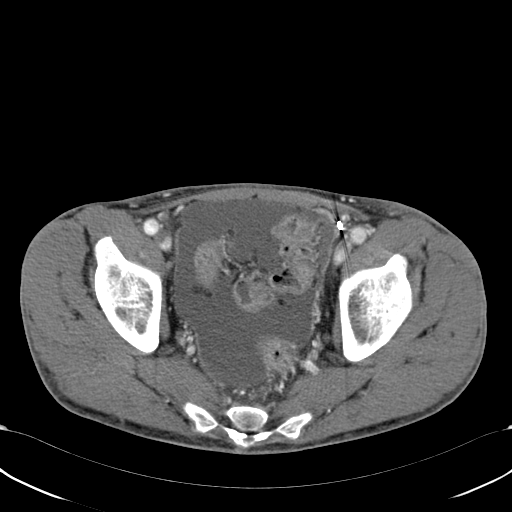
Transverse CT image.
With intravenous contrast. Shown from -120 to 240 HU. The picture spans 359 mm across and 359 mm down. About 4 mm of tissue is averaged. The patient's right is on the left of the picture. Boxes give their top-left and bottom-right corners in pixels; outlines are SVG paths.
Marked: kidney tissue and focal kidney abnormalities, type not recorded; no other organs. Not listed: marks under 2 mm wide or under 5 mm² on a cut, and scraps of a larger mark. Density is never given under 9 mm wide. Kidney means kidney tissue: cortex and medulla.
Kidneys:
The slice lies below the level of the kidney, by about 12 cm; no kidney tissue is cut.